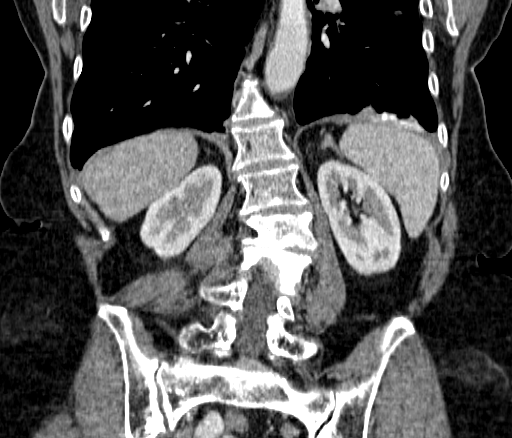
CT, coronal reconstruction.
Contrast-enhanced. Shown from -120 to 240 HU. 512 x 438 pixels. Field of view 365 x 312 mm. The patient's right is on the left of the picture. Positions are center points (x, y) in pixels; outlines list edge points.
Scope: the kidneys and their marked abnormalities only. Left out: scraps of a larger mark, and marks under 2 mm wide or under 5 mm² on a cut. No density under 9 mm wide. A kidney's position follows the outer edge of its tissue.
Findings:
Right kidney tissue: outline (204, 164) (214, 164) (222, 177) (222, 187) (220, 189) (220, 196) (217, 201) (215, 212) (208, 223) (192, 239) (188, 246) (180, 254) (175, 255) (173, 257) (164, 257) (149, 246) (147, 246) (143, 241) (142, 225) (146, 217) (147, 211) (155, 200) (157, 200) (160, 196) (169, 191) (172, 187) (176, 187) (179, 185) (185, 177) (187, 177) (197, 168) (200, 168). Left kidney tissue: outline (327, 160) (337, 160) (344, 164) (351, 164) (354, 168) (357, 168) (370, 177) (372, 177) (382, 186) (382, 190) (387, 192) (391, 202) (396, 209) (398, 221) (400, 223) (400, 254) (398, 256) (396, 263) (389, 271) (376, 272) (374, 274) (364, 274) (352, 267) (341, 251) (341, 248) (332, 233) (328, 218) (324, 213) (323, 206) (321, 204) (320, 193) (318, 190) (318, 169).
No focal abnormality is marked in either kidney on this image.